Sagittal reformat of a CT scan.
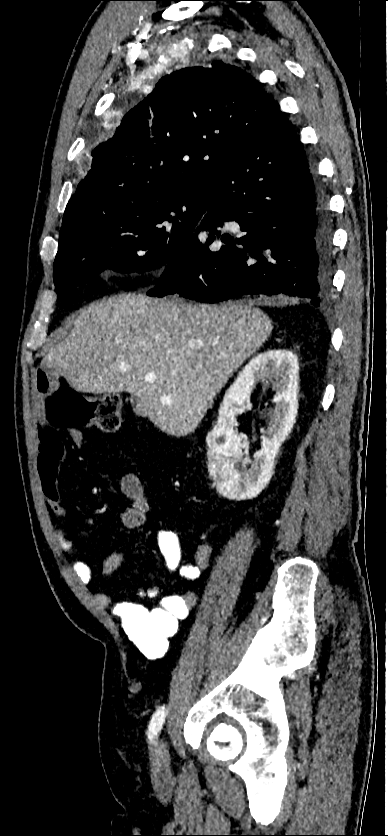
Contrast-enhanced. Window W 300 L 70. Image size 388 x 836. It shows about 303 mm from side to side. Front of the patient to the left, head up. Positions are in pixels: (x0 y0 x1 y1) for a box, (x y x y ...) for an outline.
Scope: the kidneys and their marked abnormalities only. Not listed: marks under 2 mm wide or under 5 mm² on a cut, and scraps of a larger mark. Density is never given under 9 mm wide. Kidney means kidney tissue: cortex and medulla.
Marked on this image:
Right kidney (205 346 301 503).
[{"finding": "lesion", "kidney": "right", "size": "6 x 5 mm", "location": "(216 435 225 444)"},
{"finding": "lesion", "kidney": "right", "notes": "only its edge is cut here", "location": "(231 461 243 470)"}]